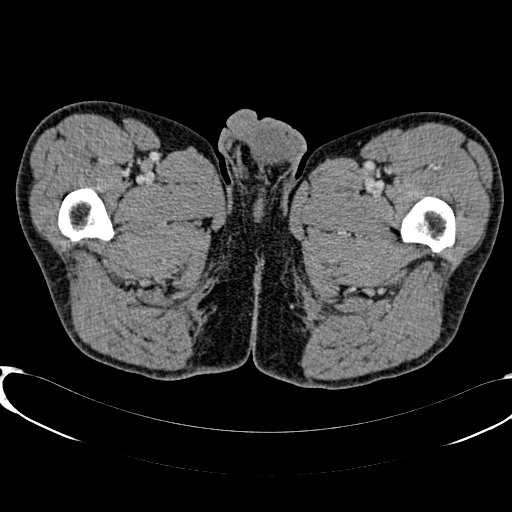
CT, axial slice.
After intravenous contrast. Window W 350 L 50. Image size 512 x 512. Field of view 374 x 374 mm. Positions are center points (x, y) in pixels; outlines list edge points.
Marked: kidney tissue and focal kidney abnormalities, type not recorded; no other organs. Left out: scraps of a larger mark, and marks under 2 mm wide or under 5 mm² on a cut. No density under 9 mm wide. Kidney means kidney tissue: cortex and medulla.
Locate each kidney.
This slice is roughly 27 cm below the level of the kidneys and shows no kidney.
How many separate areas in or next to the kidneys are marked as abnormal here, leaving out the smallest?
None.